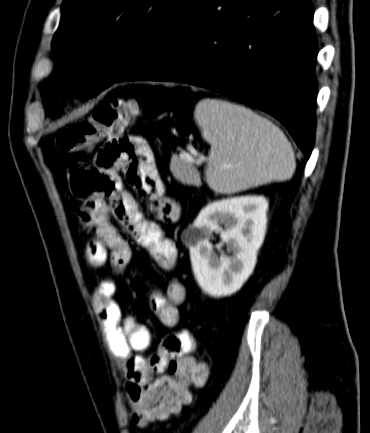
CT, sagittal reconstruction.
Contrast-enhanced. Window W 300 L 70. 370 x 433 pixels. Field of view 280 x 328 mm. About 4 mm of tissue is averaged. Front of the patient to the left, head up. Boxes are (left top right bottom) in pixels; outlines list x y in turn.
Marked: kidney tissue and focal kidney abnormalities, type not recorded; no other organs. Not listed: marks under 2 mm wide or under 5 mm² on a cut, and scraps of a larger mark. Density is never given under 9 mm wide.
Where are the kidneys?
Left kidney tissue: outline (239 196 259 196 263 197 267 201 267 229 262 246 257 257 255 268 247 281 236 293 230 296 211 297 202 291 194 276 189 248 194 247 203 238 203 234 196 226 192 225 201 210 208 204 218 200 224 200).
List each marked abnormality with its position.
- Focal lesion of the left kidney, anterior part, 17 x 16 mm, outline (189 226 197 226 203 233 203 239 196 247 193 248 186 247 181 239 181 234); average density 20 HU, lower than the kidney tissue beside it (about 120 HU).